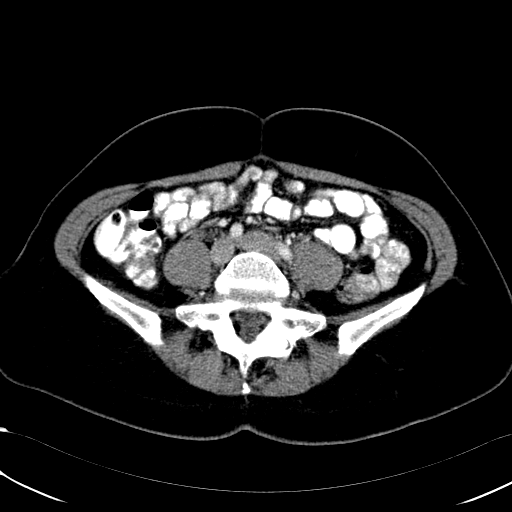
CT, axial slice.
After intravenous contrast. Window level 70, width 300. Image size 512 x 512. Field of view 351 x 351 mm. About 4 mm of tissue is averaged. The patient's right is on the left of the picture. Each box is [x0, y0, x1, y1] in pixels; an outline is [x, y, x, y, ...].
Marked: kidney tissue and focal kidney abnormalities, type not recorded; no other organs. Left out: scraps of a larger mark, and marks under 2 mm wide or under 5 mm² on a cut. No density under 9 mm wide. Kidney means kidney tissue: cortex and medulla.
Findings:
No kidney is on this slice, which lies about 4 cm below the level of the kidneys.